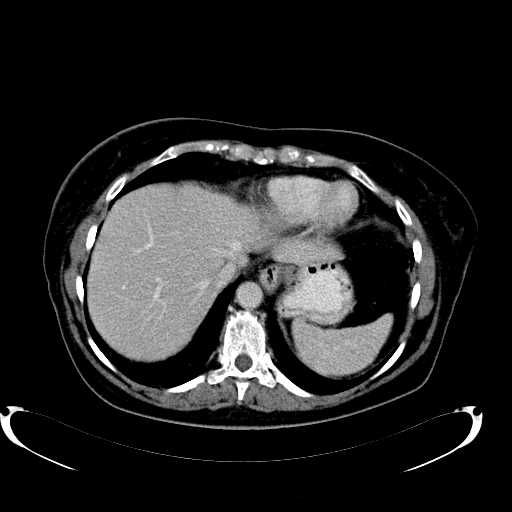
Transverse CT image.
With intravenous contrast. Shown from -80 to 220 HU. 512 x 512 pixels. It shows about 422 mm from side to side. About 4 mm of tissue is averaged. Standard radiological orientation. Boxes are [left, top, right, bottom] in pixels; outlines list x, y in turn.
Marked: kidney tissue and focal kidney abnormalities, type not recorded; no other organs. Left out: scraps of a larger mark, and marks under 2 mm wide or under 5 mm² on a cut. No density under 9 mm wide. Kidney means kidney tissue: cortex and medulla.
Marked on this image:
No kidney is on this slice, which lies about 4 cm above the level of the kidneys.